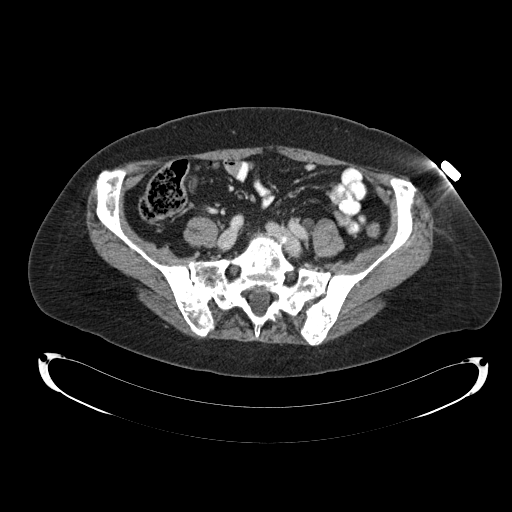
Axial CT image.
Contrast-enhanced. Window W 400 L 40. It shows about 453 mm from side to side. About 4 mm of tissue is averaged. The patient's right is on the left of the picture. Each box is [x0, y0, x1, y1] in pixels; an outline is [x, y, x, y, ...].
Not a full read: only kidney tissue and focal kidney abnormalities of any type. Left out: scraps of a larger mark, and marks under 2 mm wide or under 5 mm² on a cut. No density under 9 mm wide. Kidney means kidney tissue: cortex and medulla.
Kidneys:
No kidney is on this slice, which lies roughly 5 cm below the level of the kidneys.